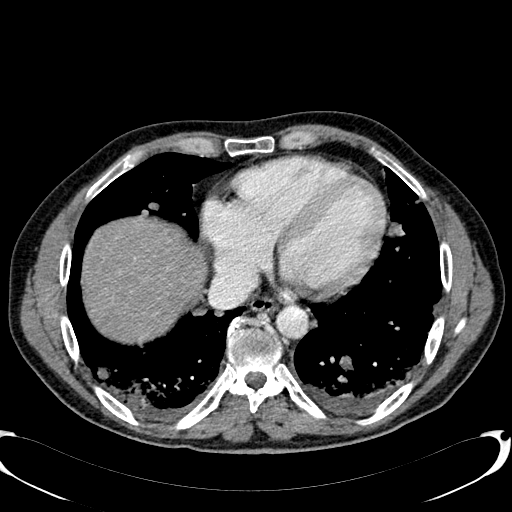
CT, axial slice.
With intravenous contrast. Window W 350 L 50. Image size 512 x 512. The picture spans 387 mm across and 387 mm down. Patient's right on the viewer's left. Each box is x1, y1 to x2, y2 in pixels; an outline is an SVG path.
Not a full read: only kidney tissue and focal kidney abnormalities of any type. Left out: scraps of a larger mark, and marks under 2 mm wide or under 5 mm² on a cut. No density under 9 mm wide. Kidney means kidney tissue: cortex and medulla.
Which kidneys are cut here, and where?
This slice is about 7 cm above the level of the kidney and shows no kidney.
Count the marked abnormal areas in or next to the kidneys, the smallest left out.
None.